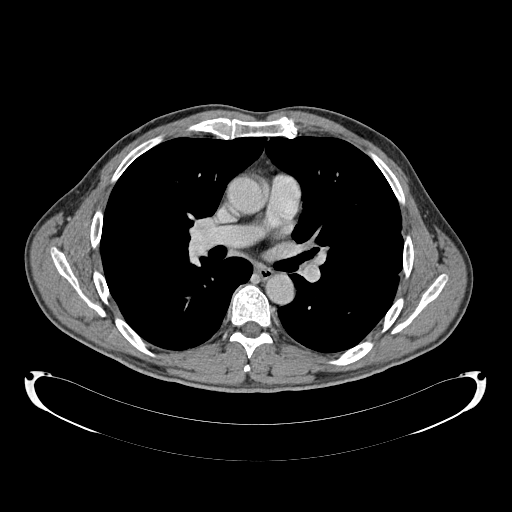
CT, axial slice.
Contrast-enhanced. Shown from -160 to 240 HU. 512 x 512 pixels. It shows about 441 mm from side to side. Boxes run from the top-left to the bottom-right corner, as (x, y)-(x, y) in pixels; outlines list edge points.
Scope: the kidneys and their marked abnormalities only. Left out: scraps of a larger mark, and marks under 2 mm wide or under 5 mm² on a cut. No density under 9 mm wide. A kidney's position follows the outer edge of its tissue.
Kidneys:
No kidney is on this slice, which lies roughly 16 cm above the level of the kidneys.